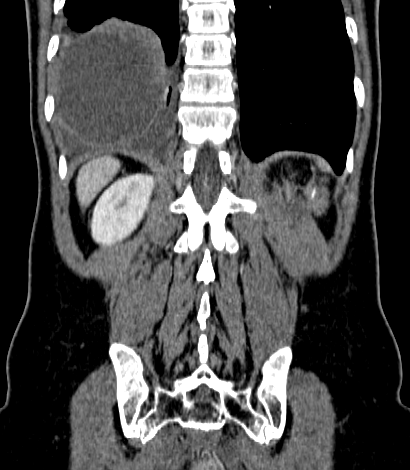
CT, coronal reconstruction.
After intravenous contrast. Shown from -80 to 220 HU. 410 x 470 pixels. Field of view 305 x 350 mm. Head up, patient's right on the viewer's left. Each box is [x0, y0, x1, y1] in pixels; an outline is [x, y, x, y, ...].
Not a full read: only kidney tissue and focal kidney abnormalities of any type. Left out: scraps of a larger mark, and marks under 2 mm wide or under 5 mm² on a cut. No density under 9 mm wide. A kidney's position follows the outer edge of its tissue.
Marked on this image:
Right kidney tissue: outline [128, 175, 148, 175, 149, 178, 152, 180, 152, 189, 149, 193, 149, 197, 145, 204, 147, 207, 145, 209, 145, 213, 138, 219, 134, 227, 134, 230, 130, 234, 119, 240, 112, 240, 110, 242, 99, 242, 98, 239, 94, 236, 92, 229, 96, 206, 100, 198, 112, 184]. No left kidney tissue is outlined on this cut, only the lesion.
- 44 x 32 mm lesion of the left kidney, outline [321, 177, 327, 178, 327, 181, 323, 184, 329, 189, 323, 191, 328, 192, 327, 197, 328, 209, 322, 214, 314, 213, 314, 211, 311, 209, 312, 207, 307, 204, 307, 201, 305, 199, 302, 190, 298, 190, 292, 193, 294, 194, 292, 198, 295, 200, 292, 204, 272, 203, 278, 199, 272, 196, 276, 196, 279, 190, 286, 186, 287, 182, 309, 183, 313, 179, 319, 179]; mean about 60 HU.
No focal abnormality is marked in the right kidney on this image.